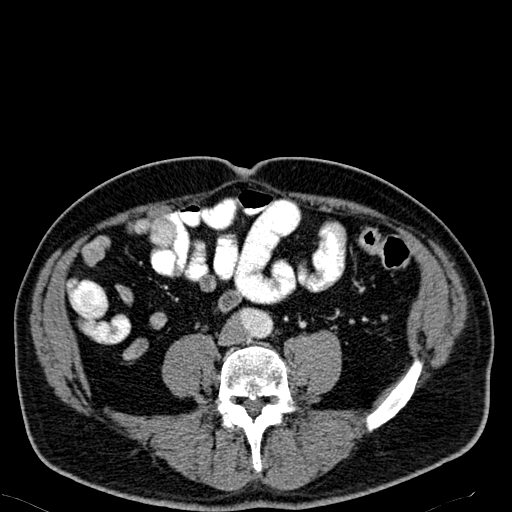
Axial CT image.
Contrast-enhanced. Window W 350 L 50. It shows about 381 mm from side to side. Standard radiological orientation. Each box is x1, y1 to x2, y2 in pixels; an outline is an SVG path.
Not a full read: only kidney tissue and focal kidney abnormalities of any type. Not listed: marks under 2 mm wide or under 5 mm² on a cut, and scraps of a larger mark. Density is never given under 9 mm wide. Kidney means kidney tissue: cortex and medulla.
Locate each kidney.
The slice lies below the level of the kidneys, by roughly 5 cm; no kidney tissue is cut.
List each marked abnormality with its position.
None.